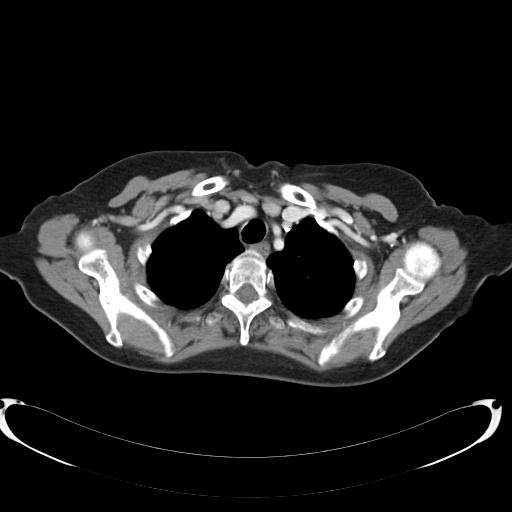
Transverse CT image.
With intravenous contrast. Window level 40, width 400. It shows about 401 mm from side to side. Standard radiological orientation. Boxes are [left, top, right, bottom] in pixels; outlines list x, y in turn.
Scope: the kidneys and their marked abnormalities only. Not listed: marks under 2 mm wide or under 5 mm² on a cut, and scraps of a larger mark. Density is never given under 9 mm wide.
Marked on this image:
The slice lies above the level of the kidneys, by about 21 cm; no kidney tissue is cut.